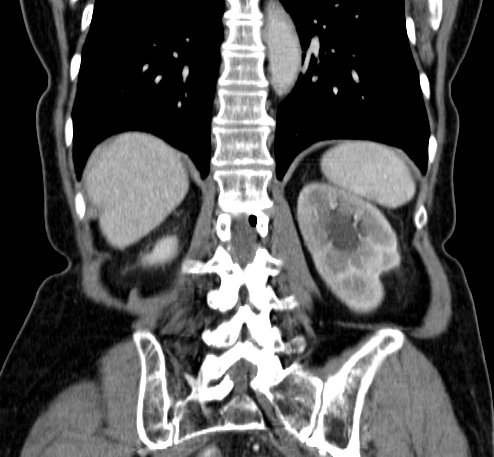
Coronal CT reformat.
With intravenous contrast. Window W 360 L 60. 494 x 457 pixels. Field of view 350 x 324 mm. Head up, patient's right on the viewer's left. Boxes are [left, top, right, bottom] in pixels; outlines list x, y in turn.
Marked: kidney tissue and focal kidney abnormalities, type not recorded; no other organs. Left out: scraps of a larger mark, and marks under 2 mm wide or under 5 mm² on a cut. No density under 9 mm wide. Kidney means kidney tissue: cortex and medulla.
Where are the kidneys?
The right renal parenchyma is at [144, 235, 180, 266]. Left kidney [295, 180, 402, 315].
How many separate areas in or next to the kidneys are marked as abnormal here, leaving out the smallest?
None.
No focal abnormality is marked in either kidney on this image.